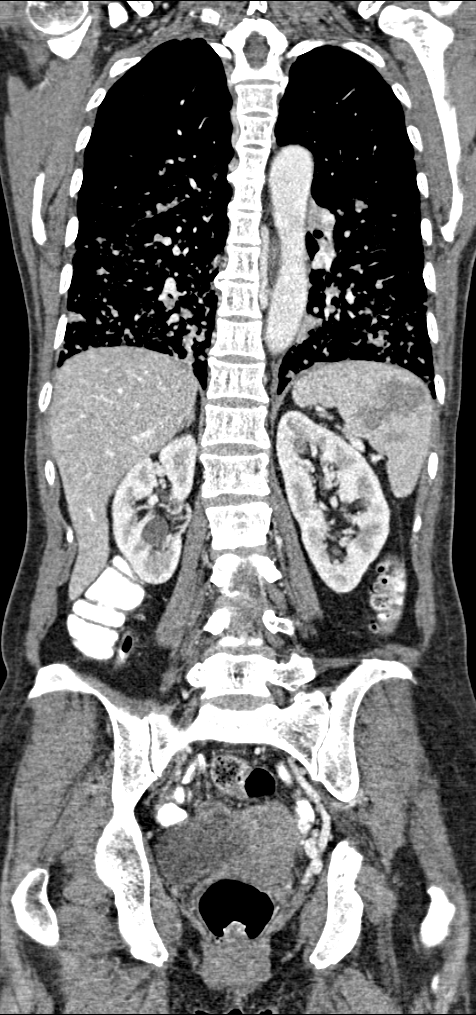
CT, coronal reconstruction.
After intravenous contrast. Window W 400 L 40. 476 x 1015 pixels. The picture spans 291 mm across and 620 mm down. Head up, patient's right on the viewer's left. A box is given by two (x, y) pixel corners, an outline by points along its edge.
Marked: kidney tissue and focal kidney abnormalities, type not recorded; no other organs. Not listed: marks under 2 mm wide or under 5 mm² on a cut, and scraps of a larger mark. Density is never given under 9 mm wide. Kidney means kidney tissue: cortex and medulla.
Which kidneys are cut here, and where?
Right kidney tissue: in two parts, outline (149, 459) (152, 461) (154, 465) (156, 465) (156, 483) (151, 493) (141, 499) (134, 508) (137, 515) (144, 522) (141, 537) (151, 546) (154, 551) (159, 551) (165, 544) (167, 537) (169, 535) (181, 536) (180, 560) (170, 579) (162, 584) (150, 584) (140, 579) (122, 554) (117, 540) (115, 538) (114, 530) (115, 494) (121, 482) (130, 469) (137, 463) and outline (182, 435) (187, 435) (196, 441) (197, 455) (192, 487) (188, 496) (182, 505) (178, 507) (174, 501) (171, 485) (160, 463) (159, 455) (171, 441). The left renal parenchyma is at (274, 409)-(392, 596).
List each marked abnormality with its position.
- 1.8 x 1.6 cm lesion of the right kidney, at (140, 515)-(170, 546); mean about 20 HU, darker than the nearby kidney tissue (about 150 HU).
The left kidney shows no marked lesion here.